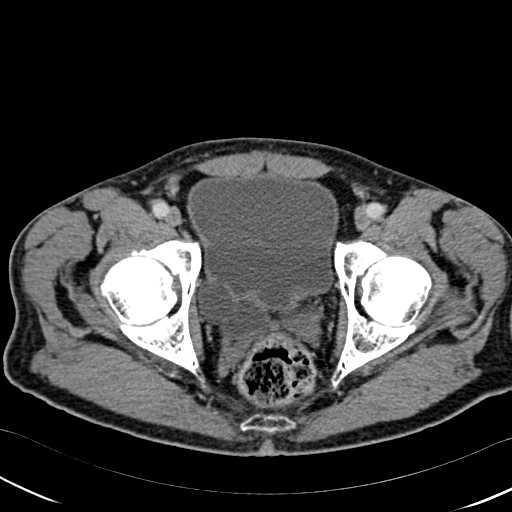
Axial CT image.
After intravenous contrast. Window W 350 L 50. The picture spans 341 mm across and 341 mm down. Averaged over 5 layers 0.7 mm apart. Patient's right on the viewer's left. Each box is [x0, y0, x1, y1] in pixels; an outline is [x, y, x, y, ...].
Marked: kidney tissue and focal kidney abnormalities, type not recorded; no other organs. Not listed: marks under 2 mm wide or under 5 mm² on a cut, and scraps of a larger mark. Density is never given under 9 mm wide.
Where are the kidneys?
The slice lies below the level of the kidneys, by roughly 17 cm; no kidney tissue is cut.
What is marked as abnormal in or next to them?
None.